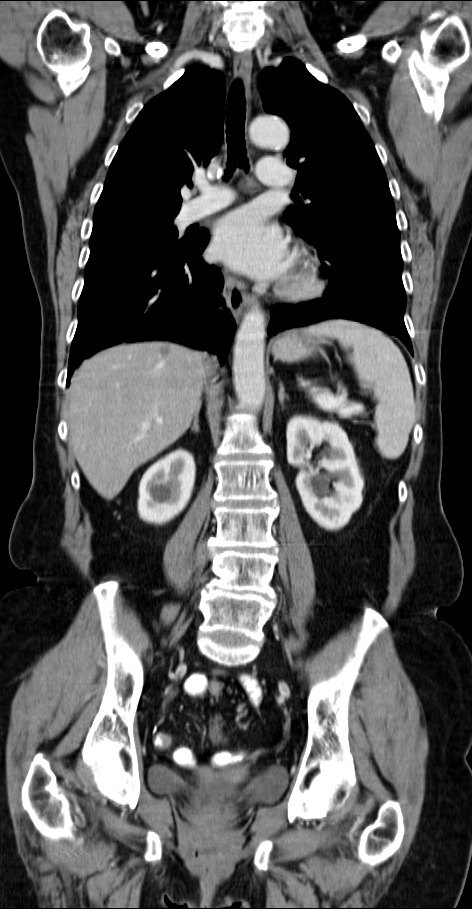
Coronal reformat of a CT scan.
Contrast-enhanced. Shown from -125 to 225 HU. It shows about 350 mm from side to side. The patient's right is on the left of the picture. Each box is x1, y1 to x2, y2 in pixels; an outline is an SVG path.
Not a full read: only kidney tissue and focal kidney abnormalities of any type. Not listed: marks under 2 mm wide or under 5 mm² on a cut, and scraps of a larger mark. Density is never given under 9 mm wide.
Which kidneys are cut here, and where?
Right kidney x1=136 y1=443 x2=198 y2=527. The left renal parenchyma is at x1=284 y1=414 x2=366 y2=533.
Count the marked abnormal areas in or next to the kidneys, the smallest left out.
Two.
Lesion of the right kidney, 18 x 15 mm, at x1=149 y1=483 x2=173 y2=504; mean about 15 HU, near water density.
Lesion of the left kidney, mid portion, 18 x 16 mm, at x1=310 y1=472 x2=334 y2=496; about 10 HU inside, close to water in density, lower than the kidney tissue beside it (about 110 HU).